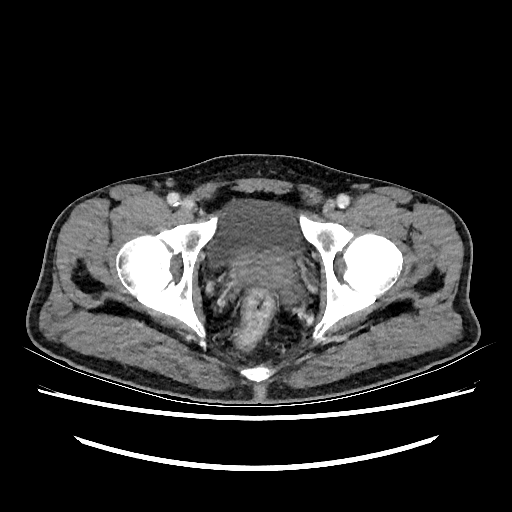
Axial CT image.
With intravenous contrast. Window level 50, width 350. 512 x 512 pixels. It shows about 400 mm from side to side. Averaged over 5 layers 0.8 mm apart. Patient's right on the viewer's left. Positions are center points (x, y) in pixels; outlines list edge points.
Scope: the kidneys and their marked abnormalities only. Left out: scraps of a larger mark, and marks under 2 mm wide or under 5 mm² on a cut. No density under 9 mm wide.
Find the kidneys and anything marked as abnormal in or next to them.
This slice is roughly 17 cm below the level of the kidneys and shows no kidney.